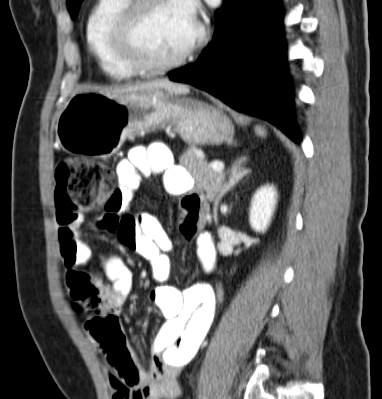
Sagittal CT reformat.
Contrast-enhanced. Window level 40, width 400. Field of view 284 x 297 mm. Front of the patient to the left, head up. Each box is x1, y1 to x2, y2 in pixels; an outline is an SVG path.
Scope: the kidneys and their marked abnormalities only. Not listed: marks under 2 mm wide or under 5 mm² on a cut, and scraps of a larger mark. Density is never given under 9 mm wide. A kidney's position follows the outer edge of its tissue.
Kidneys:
Left kidney tissue: x1=247 y1=183 x2=278 y2=234.
No focal abnormality is marked in the left kidney on this image.